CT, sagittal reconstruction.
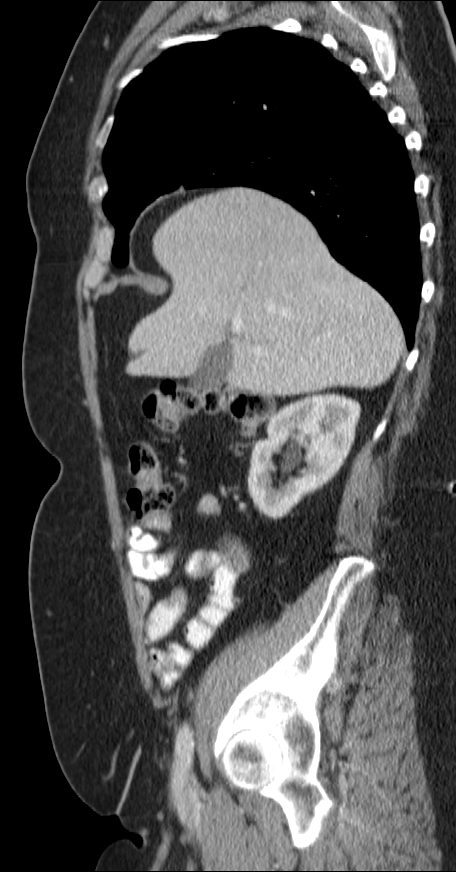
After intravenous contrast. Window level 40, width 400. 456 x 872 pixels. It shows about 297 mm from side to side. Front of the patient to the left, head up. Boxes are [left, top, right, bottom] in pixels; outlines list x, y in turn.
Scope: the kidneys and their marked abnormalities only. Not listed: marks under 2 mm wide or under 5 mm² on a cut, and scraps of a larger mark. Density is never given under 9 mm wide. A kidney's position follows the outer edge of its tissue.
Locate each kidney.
The right renal parenchyma is at [246, 391, 362, 522].
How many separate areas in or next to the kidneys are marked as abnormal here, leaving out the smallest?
None.
No focal abnormality is marked in the right kidney on this image.